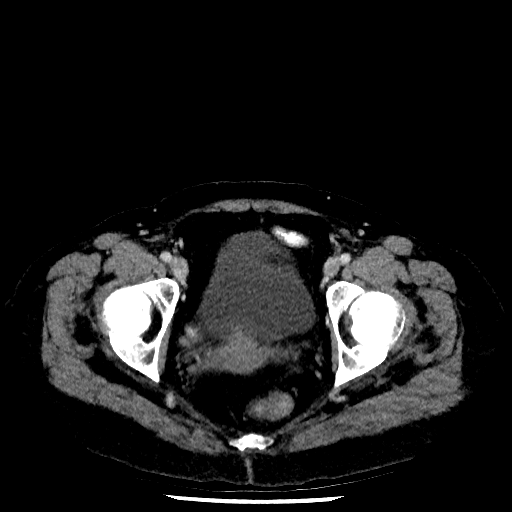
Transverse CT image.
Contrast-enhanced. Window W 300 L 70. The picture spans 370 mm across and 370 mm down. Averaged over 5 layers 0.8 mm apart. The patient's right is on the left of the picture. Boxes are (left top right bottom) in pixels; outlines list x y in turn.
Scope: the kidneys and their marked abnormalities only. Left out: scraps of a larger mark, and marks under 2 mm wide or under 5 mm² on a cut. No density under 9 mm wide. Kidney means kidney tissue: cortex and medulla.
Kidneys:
This slice is roughly 13 cm below the level of the kidneys and shows no kidney.